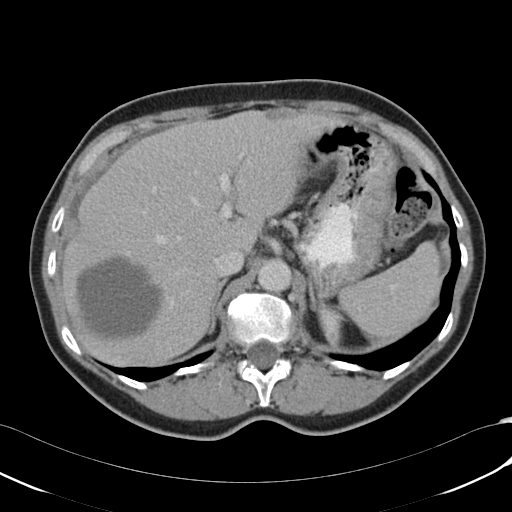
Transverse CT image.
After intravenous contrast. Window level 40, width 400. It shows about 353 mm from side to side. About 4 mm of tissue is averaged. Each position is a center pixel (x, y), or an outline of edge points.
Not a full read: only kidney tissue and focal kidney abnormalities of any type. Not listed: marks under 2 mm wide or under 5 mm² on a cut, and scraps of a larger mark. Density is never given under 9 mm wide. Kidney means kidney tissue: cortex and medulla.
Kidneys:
The right kidney is not seen on this cut. Left kidney tissue: outline (322, 310) (333, 310) (340, 320) (340, 329) (341, 331) (339, 340) (336, 344) (330, 343) (325, 337) (324, 326) (320, 319) (320, 312), at the level of its upper pole.
Left renal lesion, at center (332, 336); smaller than 5 mm in this plane.